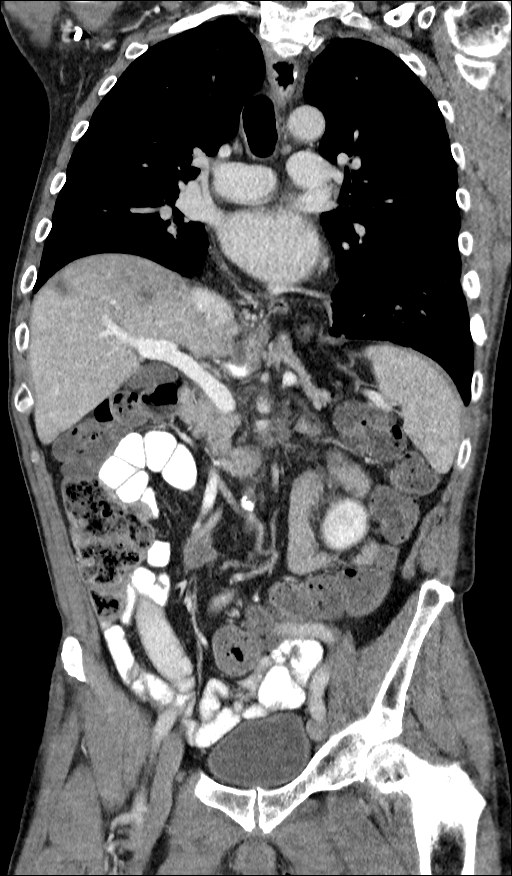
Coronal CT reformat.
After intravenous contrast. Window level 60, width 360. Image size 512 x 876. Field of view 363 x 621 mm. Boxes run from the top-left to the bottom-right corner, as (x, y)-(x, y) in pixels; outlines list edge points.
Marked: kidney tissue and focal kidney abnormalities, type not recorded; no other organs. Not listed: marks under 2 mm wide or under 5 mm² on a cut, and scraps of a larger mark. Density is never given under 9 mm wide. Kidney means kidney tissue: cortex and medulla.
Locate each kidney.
The right kidney is not seen on this cut. The left renal parenchyma is at (321, 497)-(369, 552).
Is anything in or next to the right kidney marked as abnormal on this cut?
No.
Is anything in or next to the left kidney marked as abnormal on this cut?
No. The left kidney shows no marked lesion here.